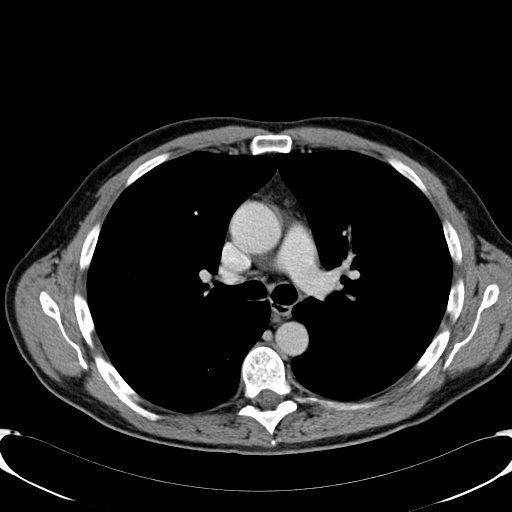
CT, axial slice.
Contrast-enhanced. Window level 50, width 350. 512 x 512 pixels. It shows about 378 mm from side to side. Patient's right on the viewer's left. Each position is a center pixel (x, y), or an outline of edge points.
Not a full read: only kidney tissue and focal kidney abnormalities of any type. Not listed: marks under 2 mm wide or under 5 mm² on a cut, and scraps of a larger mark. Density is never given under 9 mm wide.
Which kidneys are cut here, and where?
No kidney is on this slice, which lies about 18 cm above the level of the kidney.
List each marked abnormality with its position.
None.